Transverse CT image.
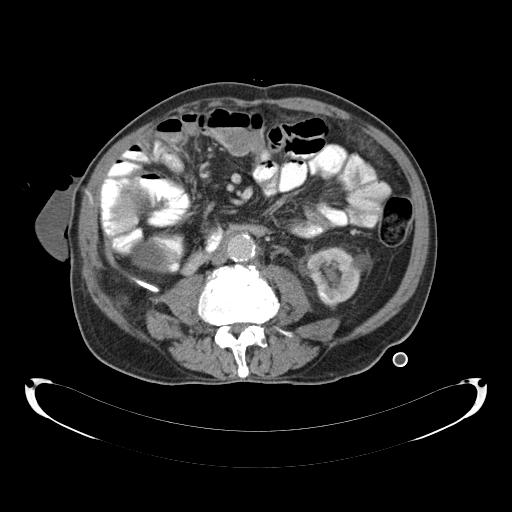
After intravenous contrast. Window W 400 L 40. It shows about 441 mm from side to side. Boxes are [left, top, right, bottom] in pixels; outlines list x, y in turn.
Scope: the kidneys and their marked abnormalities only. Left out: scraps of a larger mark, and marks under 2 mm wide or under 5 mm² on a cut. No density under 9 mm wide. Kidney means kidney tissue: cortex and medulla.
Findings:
No right kidney tissue is outlined on this cut, only the focal abnormality. Left kidney tissue: outline [324, 248, 343, 248, 347, 250, 353, 256, 355, 256, 351, 264, 352, 266, 355, 269, 359, 269, 362, 274, 361, 285, 357, 292, 348, 300, 332, 307, 326, 307, 320, 301, 317, 294, 318, 285, 312, 281, 311, 277, 309, 277, 311, 271, 308, 269, 307, 264, 310, 255].
Focal abnormality of the right kidney, at [119, 295, 129, 306]; only its edge is cut here. 39 mm focal abnormality of the right kidney, outline [150, 238, 153, 238, 159, 246, 167, 251, 169, 254, 170, 271, 165, 273, 157, 273, 152, 269, 139, 267, 133, 263, 129, 254, 130, 248, 137, 242]; attenuation near 25 HU. 17 mm focal abnormality of the left kidney, medial part, at [298, 255, 312, 277]; mean about 15 HU, close to water in density. Focal abnormality of the left kidney, lateral part, 17 mm, at [350, 252, 372, 272]; attenuation near 5 HU, darker than the nearby kidney tissue (about 105 HU).